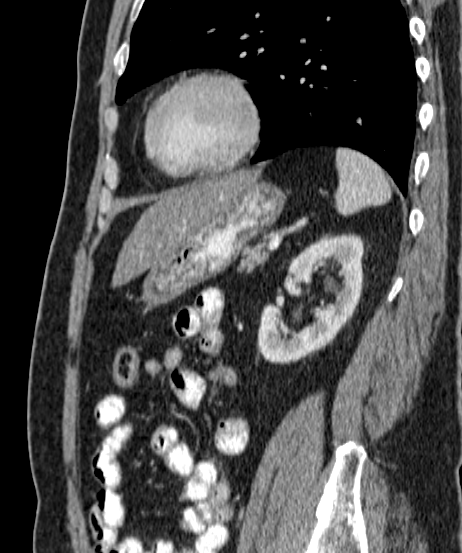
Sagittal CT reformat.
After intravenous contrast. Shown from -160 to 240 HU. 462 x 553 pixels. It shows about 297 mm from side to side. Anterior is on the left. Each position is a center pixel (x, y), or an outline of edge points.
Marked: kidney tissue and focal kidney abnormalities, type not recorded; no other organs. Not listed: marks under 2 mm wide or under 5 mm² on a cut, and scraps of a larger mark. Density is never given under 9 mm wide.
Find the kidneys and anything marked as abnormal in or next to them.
Left kidney tissue: outline (343, 233) (351, 233) (357, 236) (363, 243) (363, 254) (361, 256) (361, 294) (352, 315) (342, 329) (335, 335) (329, 343) (317, 350) (314, 350) (307, 357) (303, 357) (293, 362) (272, 362) (267, 359) (259, 350) (259, 327) (261, 316) (265, 313) (266, 308) (269, 308) (271, 306) (278, 306) (276, 328) (281, 332) (283, 338) (289, 338) (295, 332) (299, 331) (303, 327) (309, 327) (315, 323) (317, 306) (319, 304) (324, 306) (330, 306) (338, 298) (342, 288) (342, 270) (337, 262) (324, 262) (322, 266) (315, 266) (313, 268) (314, 277) (300, 291) (303, 294) (290, 294) (288, 291) (286, 285) (290, 281) (290, 269) (298, 257) (307, 248) (324, 238) (327, 238) (329, 236) (339, 236).